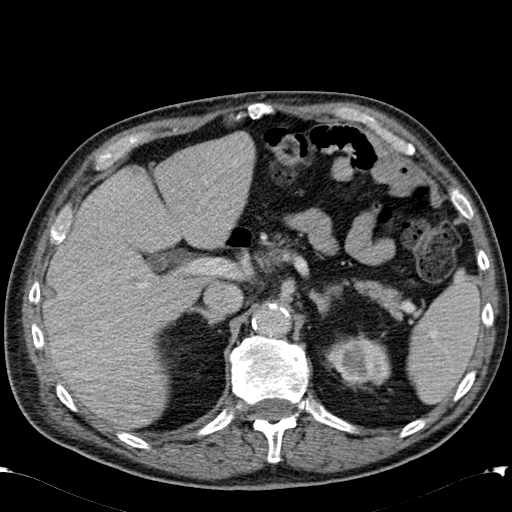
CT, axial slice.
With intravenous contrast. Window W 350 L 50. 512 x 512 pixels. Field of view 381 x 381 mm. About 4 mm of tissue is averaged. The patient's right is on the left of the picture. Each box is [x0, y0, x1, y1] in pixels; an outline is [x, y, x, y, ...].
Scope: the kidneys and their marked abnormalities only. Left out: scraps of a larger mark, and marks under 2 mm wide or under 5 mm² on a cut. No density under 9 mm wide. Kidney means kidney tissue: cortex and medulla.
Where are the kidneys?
This cut lies at the very end of the right kidney. The left renal parenchyma is at [325, 336, 392, 387]; the slice crosses its upper pole.
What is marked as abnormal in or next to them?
None to list on this cut.